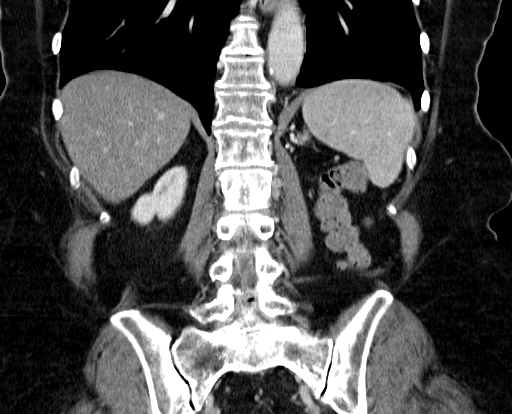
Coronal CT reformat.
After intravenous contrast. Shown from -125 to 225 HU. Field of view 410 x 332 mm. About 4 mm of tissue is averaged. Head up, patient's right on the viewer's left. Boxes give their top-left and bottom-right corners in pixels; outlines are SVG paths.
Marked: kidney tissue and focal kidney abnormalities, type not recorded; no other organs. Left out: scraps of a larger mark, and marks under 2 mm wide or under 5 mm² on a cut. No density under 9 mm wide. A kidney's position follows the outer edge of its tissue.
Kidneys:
Right kidney tissue: outline M173 167H183L186 169V176L183 182L182 199L176 204L172 211V215L165 221H161L157 217H154L149 221H139L134 219L131 216V213L137 205L140 197L149 194L159 180Z. The left kidney is not seen on this cut.
No focal abnormality is marked in the right kidney on this image.